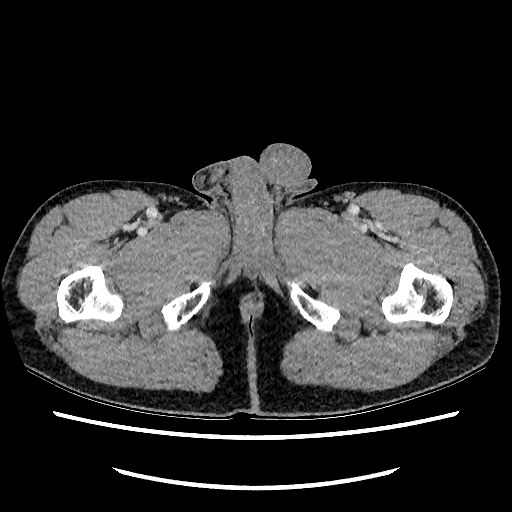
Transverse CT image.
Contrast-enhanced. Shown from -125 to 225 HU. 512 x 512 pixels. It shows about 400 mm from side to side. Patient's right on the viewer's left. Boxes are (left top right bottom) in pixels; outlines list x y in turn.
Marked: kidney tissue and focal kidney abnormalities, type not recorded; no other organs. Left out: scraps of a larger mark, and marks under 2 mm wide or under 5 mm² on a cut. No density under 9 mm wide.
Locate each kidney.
The slice lies below the level of the kidneys, by about 26 cm; no kidney tissue is cut.
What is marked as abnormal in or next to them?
None.